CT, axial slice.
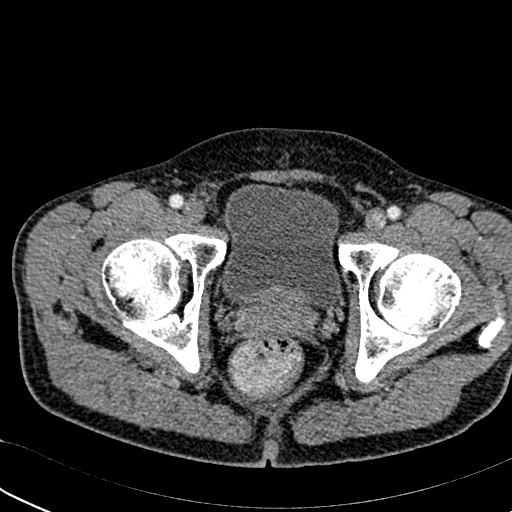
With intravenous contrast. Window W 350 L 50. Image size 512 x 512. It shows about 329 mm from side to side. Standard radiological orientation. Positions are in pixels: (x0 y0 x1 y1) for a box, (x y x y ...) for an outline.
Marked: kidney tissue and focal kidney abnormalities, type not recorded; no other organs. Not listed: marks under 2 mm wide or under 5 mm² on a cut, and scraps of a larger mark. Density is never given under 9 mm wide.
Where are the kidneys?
The slice lies below the level of the kidney, by about 18 cm; no kidney tissue is cut.
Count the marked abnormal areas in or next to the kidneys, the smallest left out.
None.